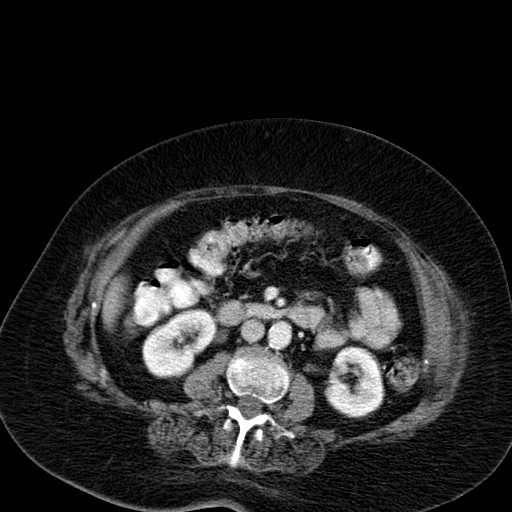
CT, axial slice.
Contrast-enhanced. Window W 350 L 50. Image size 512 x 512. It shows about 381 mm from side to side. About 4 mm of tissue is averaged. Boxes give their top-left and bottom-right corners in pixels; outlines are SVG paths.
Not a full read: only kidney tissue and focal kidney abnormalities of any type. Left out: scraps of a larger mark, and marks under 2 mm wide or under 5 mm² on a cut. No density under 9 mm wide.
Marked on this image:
The right renal parenchyma is at x1=142 y1=308 x2=217 y2=380. Left kidney x1=325 y1=346 x2=386 y2=419.
No focal abnormality is recorded in either kidney on this cut.